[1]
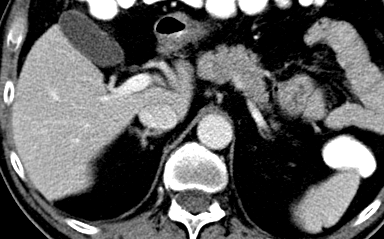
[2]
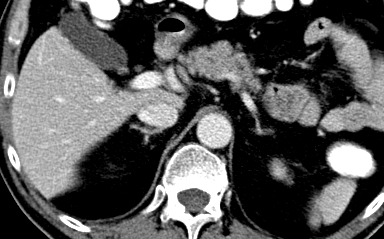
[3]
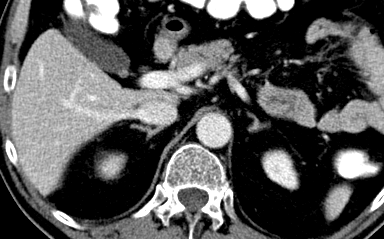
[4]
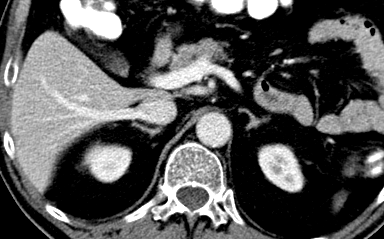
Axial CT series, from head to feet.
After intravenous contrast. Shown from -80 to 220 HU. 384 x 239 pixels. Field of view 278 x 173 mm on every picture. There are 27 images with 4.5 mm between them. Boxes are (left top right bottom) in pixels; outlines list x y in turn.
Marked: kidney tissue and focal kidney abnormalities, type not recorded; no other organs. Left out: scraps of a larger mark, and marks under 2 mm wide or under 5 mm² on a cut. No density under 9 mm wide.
The left kidney comes into view on image 2. Right kidney: first seen on image 3. Images 1 to 4: no focal lesion recorded.
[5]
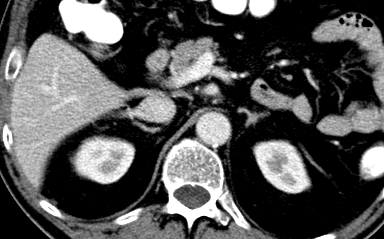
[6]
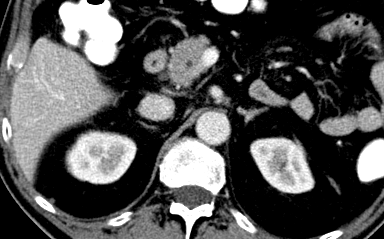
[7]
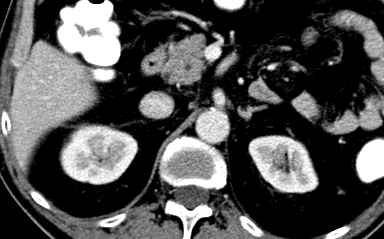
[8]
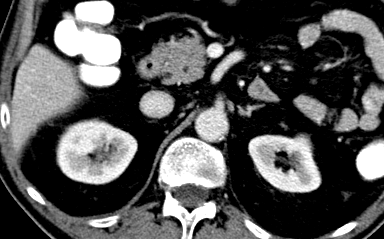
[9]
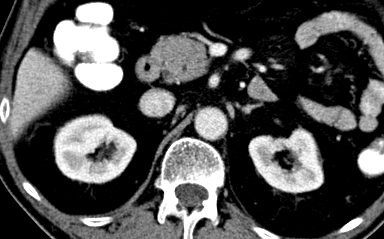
On image 8, right kidney (57 119 140 187) and left kidney (246 132 323 194). Images 5 to 9: no focal lesion recorded.
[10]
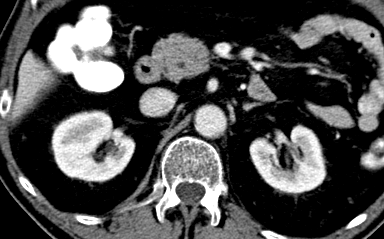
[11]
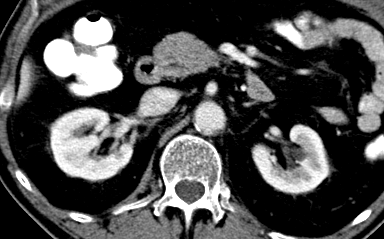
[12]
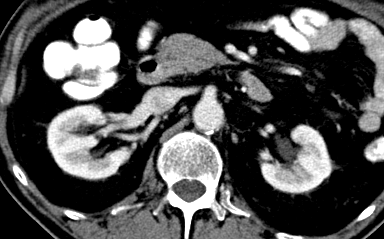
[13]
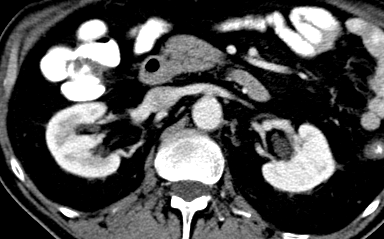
On image 11, right kidney (50 106 135 182) and left kidney (250 123 331 196). No focal lesion is marked on images 10 to 13.
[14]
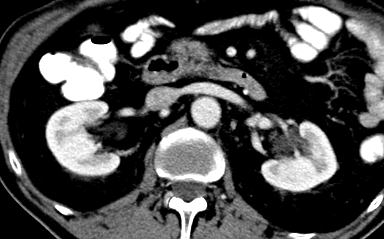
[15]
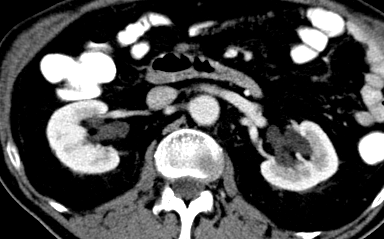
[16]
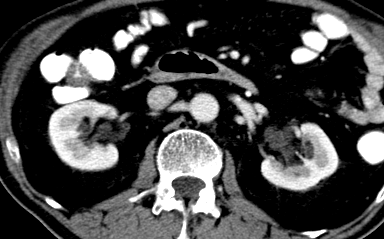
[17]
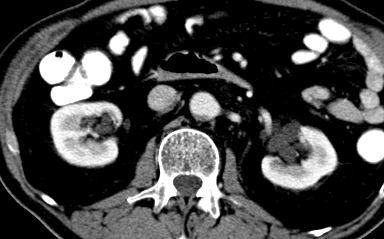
Image 17: right kidney (49 100 123 170) and left kidney (259 124 339 192). No focal lesion is marked on images 14 to 17.
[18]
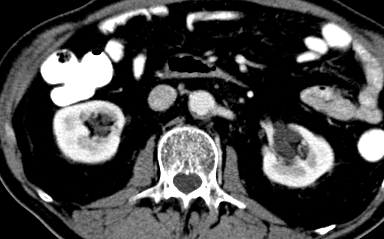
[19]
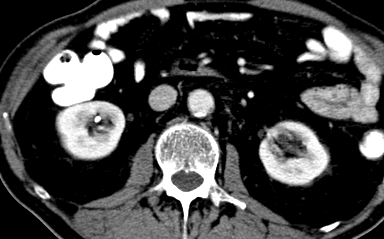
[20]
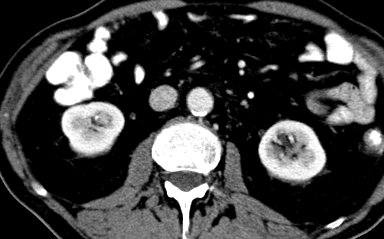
Image 20: right kidney (59 100 127 157) and left kidney (256 119 328 183). No focal lesion is marked on images 18 to 20.
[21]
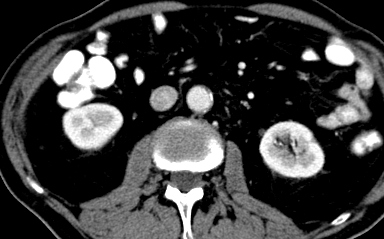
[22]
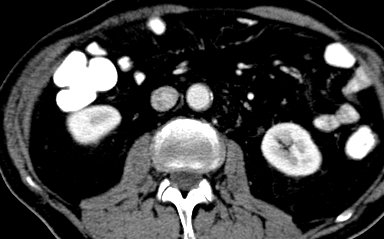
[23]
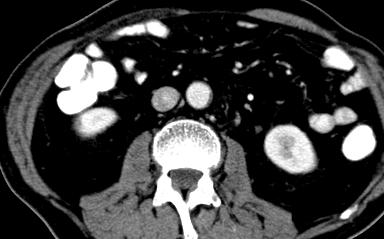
On image 21, right kidney (61 101 125 152) and left kidney (258 119 326 181). No focal lesion is marked on images 21 to 23.
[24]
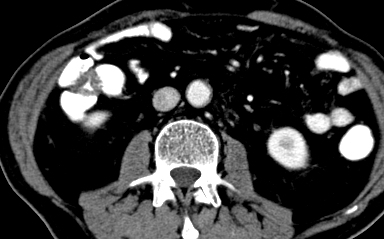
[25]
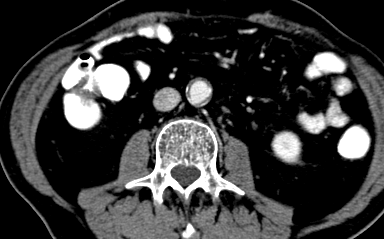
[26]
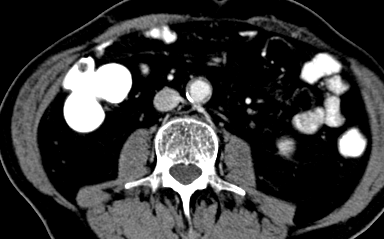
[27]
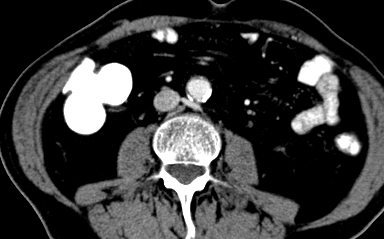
Images 24 to 27: no focal lesion recorded. Right kidney: last seen on image 24. Left kidney: last seen on image 26.
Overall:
Right kidney: about 10.5 cm long, about 130 mL of kidney tissue, no marked focal lesions.
The left kidney measures about 11.5 cm from pole to pole (tissue volume about 130 mL), with no marked focal lesions.